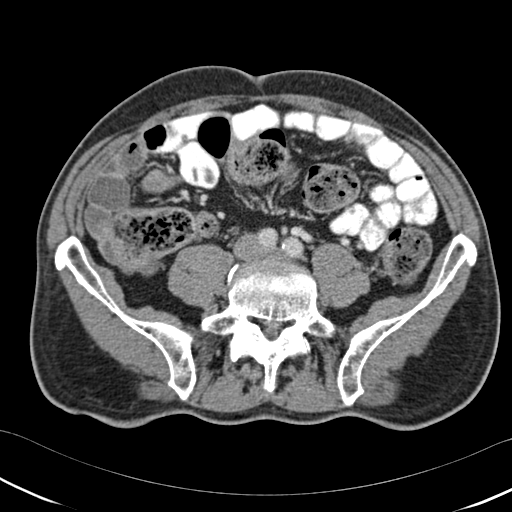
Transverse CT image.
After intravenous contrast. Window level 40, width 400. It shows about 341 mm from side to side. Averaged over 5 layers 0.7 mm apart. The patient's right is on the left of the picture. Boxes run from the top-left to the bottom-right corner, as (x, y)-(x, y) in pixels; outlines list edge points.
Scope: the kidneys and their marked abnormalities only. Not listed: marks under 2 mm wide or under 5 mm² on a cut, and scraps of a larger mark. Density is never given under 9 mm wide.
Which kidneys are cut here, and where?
No kidney is on this slice, which lies roughly 5 cm below the level of the kidneys.
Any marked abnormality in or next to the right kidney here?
No.
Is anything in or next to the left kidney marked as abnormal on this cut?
No.